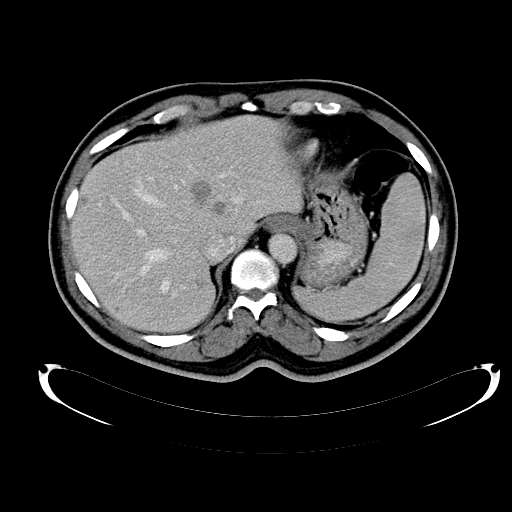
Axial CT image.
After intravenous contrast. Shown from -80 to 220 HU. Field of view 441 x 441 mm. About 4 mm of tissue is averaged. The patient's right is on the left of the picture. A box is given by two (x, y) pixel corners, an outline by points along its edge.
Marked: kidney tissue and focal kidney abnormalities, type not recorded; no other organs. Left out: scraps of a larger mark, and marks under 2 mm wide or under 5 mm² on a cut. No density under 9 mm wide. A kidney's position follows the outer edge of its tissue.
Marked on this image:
This slice is about 3 cm above the level of the kidneys and shows no kidney.